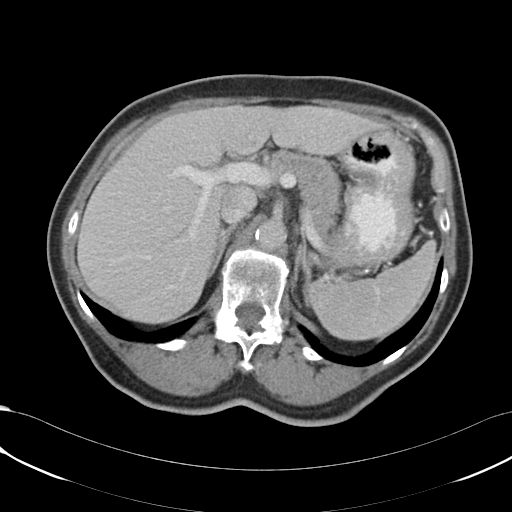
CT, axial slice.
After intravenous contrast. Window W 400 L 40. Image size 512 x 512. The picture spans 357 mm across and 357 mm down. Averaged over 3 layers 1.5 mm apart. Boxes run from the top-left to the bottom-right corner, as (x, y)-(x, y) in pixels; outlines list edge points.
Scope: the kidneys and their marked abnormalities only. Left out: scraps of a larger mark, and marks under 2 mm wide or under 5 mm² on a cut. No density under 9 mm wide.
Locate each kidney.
The slice lies above the level of the kidneys, by less than 3 cm; no kidney tissue is cut.
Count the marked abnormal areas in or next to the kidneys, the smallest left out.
None.